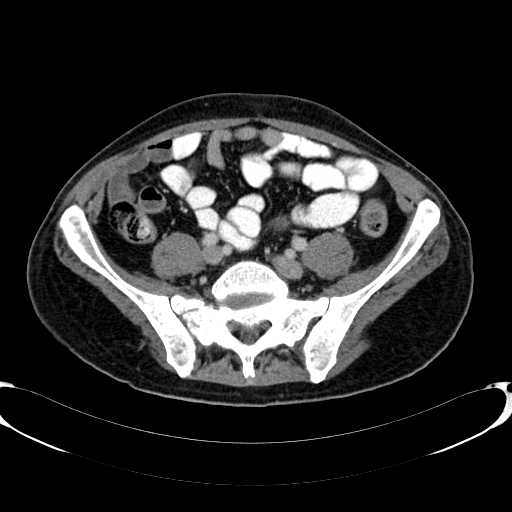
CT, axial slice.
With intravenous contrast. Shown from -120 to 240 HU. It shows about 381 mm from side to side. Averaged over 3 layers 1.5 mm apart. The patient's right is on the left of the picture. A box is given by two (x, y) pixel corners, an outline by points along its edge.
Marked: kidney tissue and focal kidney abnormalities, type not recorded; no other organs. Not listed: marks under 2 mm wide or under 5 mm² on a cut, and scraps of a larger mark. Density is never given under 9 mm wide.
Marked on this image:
The slice lies below the level of the kidneys, by roughly 8 cm; no kidney tissue is cut.